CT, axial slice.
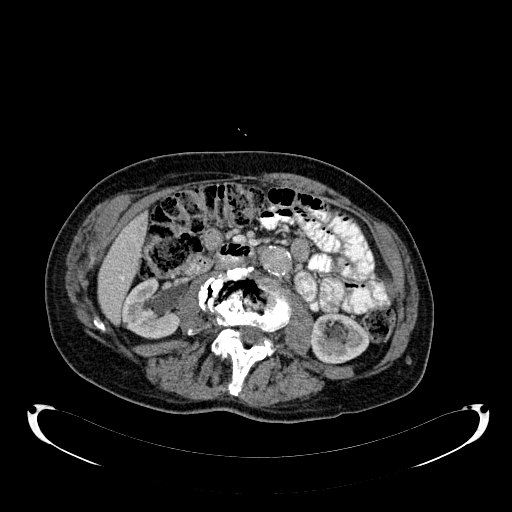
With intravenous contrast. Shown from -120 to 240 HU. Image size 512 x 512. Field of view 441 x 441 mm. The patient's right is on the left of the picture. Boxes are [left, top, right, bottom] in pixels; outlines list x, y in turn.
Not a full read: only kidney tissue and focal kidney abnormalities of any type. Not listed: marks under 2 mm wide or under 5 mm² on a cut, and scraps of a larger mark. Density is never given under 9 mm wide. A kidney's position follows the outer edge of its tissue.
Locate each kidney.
Right kidney tissue: outline [149, 279, 157, 279, 159, 287, 150, 300, 145, 303, 145, 308, 147, 310, 156, 312, 160, 317, 174, 313, 180, 318, 178, 329, 171, 336, 159, 339, 147, 339, 137, 336, 134, 332, 128, 329, 128, 323, 124, 322, 123, 320, 122, 308, 125, 300, 127, 299, 131, 291, 139, 283], cut through its interpolar region. Left kidney tissue: outline [327, 313, 337, 313, 337, 315, 345, 315, 351, 317, 356, 322, 365, 327, 366, 332, 369, 335, 370, 334, 370, 342, 366, 351, 352, 360, 344, 363, 338, 363, 337, 365, 332, 365, 331, 363, 325, 363, 318, 360, 312, 351, 311, 338, 317, 319, 319, 317, 326, 315].
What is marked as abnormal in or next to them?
Abnormality of the right kidney, lateral part, 6 mm, at [121, 321, 129, 329].
The left kidney shows no marked abnormality here.